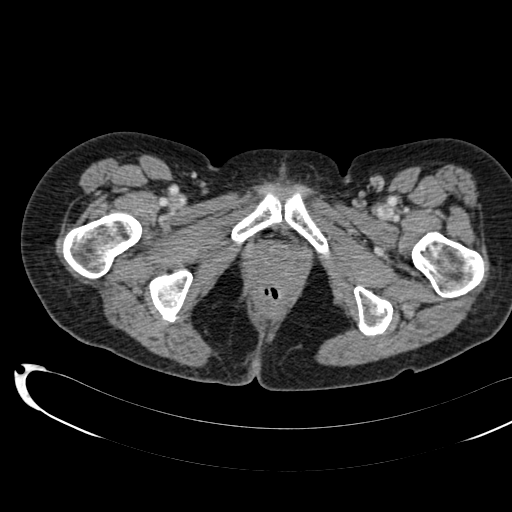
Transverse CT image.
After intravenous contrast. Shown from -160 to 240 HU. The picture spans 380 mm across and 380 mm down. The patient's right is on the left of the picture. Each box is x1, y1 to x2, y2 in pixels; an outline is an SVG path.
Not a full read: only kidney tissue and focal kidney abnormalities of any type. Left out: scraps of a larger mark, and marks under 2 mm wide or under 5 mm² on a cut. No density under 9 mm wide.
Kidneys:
No kidney is on this slice, which lies roughly 24 cm below the level of the kidneys.